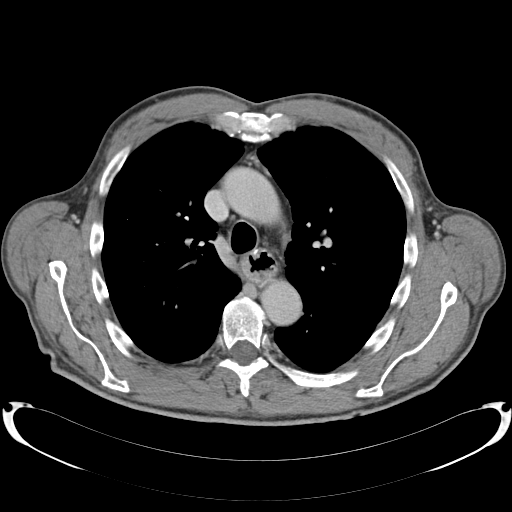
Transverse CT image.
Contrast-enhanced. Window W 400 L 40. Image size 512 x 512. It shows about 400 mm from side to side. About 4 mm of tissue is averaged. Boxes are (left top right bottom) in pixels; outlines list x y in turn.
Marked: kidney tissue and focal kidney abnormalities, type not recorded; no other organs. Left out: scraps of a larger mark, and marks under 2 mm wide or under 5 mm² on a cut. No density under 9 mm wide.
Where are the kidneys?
This slice is about 13 cm above the level of the kidneys and shows no kidney.
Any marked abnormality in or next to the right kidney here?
No.
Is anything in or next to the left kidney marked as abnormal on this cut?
No.